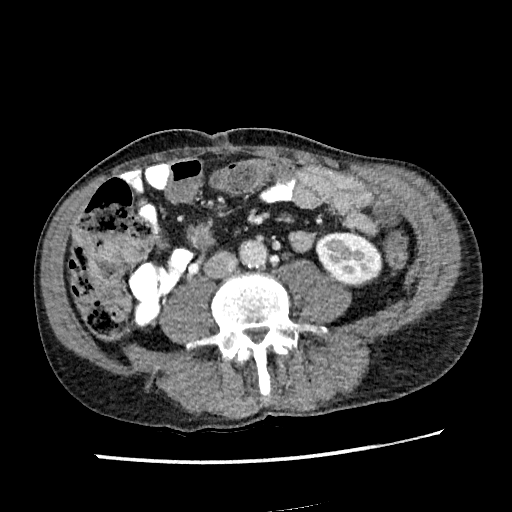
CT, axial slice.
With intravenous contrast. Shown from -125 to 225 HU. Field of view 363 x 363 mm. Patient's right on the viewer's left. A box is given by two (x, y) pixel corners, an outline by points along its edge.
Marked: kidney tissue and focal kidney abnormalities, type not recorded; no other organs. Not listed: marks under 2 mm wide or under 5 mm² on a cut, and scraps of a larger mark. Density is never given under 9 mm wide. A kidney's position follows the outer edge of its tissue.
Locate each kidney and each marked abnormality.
No right kidney on this image. The left renal parenchyma is at (314, 231)-(384, 287), at the level of its lower pole.
No lesion is recorded in the left kidney on this cut.